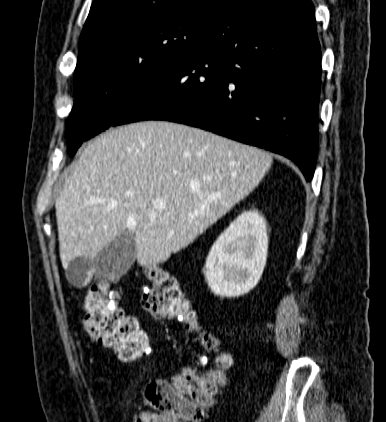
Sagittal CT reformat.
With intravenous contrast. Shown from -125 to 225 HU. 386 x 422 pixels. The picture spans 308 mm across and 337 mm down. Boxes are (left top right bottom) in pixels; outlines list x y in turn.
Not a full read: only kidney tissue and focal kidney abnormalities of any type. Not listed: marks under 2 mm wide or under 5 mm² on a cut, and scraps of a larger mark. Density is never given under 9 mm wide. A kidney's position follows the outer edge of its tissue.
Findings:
Right kidney tissue: (202 208 270 299).
0.6 x 0.4 cm lesion of the right kidney, anterior part, at (201 266 208 275).